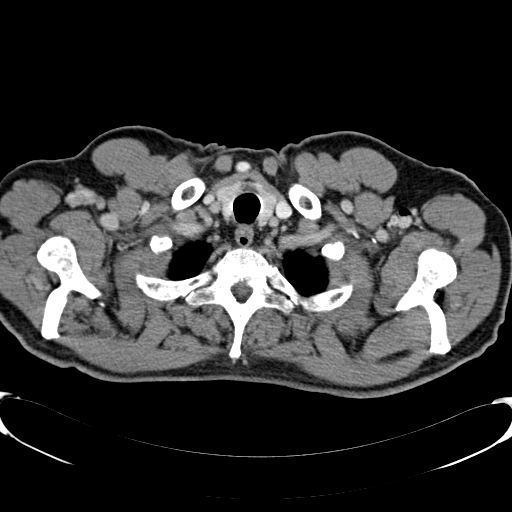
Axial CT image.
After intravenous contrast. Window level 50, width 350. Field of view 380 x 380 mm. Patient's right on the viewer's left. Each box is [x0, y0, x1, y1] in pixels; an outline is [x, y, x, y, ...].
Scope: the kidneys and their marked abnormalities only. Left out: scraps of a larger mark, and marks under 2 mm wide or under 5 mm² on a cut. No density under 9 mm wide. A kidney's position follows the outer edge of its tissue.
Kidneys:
This slice is about 27 cm above the level of the kidneys and shows no kidney.